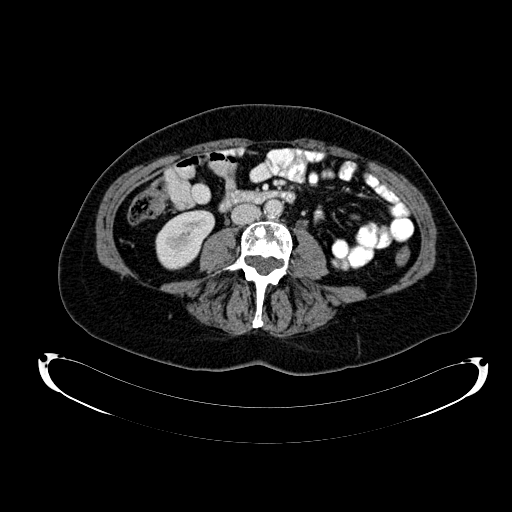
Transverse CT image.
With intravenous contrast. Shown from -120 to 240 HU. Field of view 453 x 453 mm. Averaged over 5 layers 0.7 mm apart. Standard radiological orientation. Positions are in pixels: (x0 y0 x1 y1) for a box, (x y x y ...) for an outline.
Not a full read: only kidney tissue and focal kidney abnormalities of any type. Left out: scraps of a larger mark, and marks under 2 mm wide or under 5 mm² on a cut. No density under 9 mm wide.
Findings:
Right kidney tissue: outline (189 211 210 212 215 220 214 227 212 228 211 232 203 239 197 257 188 266 179 269 168 269 159 260 156 246 157 235 170 220 176 216 179 216), cut through its lower third. No left kidney on this image.
No lesion is recorded in the right kidney on this cut.